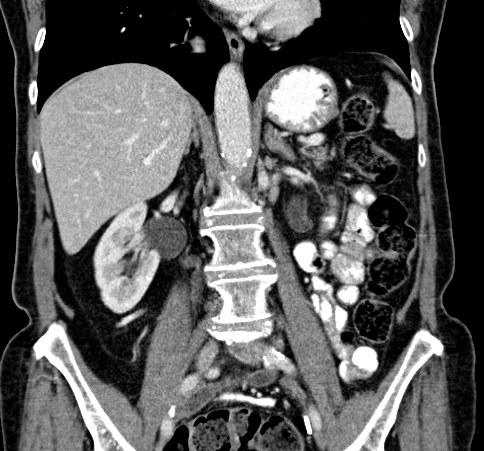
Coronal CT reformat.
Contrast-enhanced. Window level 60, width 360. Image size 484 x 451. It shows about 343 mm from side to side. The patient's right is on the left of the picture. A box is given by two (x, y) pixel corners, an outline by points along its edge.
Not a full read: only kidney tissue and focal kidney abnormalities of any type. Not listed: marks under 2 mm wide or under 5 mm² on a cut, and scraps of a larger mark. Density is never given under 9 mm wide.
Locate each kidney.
Right kidney tissue: (93, 198)-(162, 316). No left kidney on this image.
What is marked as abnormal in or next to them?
No focal abnormality is marked in the right kidney on this image.